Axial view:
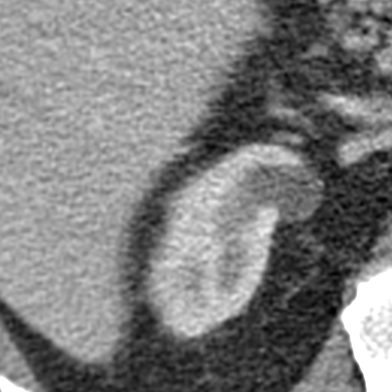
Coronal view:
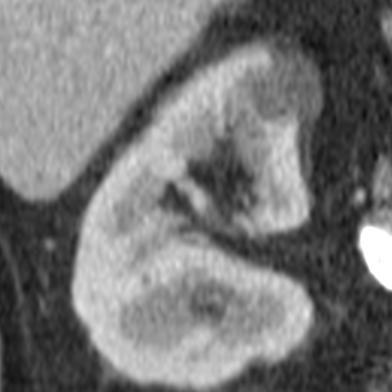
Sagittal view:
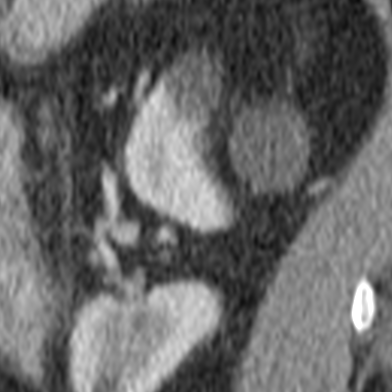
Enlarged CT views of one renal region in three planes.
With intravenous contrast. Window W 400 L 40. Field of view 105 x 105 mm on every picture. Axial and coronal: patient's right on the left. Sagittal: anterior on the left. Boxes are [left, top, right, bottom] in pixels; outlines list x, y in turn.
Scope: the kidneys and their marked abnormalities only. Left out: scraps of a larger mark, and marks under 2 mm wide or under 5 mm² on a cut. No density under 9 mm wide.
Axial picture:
Right kidney tissue: outline [243, 143, 281, 143, 286, 148, 296, 152, 306, 163, 292, 173, 277, 170, 274, 167, 262, 167, 253, 173, 249, 180, 249, 187, 255, 199, 260, 203, 271, 203, 281, 213, 282, 219, 276, 229, 267, 256, 267, 266, 263, 278, 242, 308, 232, 318, 223, 321, 211, 333, 202, 333, 199, 336, 174, 336, 168, 331, 175, 328, 164, 324, 152, 299, 152, 255, 155, 250, 155, 243, 167, 218, 173, 195, 195, 173, 213, 161, 229, 154]; the slice crosses its upper third.
Lesion of the right kidney, anteromedial part, 20 by 16 mm, at [246, 162, 323, 223]; average density 10 HU, lower than the kidney tissue beside it (about 115 HU).
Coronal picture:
Right kidney tissue: outline [244, 43, 258, 43, 279, 50, 274, 61, 272, 74, 261, 77, 252, 85, 250, 95, 258, 110, 263, 114, 278, 115, 295, 110, 298, 112, 300, 120, 308, 118, 312, 120, 303, 161, 312, 207, 311, 215, 305, 217, 296, 226, 281, 233, 260, 234, 241, 226, 236, 215, 237, 208, 252, 202, 245, 195, 247, 186, 238, 166, 239, 158, 232, 145, 217, 143, 213, 144, 206, 154, 199, 155, 193, 162, 191, 169, 170, 187, 168, 191, 171, 197, 166, 202, 173, 207, 174, 216, 166, 235, 191, 239, 199, 244, 213, 245, 228, 256, 251, 267, 279, 273, 304, 285, 311, 306, 311, 326, 286, 357, 259, 364, 247, 372, 233, 376, 210, 391, 174, 388, 161, 384, 149, 384, 141, 379, 125, 378, 112, 369, 94, 338, 83, 325, 71, 287, 76, 249, 88, 213, 88, 206, 117, 169, 120, 163, 119, 157, 146, 130, 176, 89, 186, 83, 196, 71].
Lesion of the right kidney, medial upper third, 19 by 19 mm, at [248, 52, 323, 123].
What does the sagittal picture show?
Right kidney tissue: in two parts, outline [183, 282, 211, 285, 221, 308, 214, 326, 200, 337, 177, 372, 169, 375, 154, 391, 117, 391, 117, 376, 113, 373, 102, 374, 99, 377, 100, 382, 93, 391, 71, 391, 75, 325, 93, 306, 108, 301, 121, 306, 137, 307, 147, 298, 156, 284] and outline [162, 76, 167, 77, 175, 99, 182, 109, 211, 111, 212, 113, 212, 136, 208, 164, 227, 201, 222, 226, 201, 228, 181, 225, 170, 217, 160, 216, 143, 195, 137, 194, 133, 190, 126, 164, 133, 129, 140, 110].
Right renal lesion, at [90, 371, 120, 391]; cut off by the picture's edge. 16 by 13 mm lesion of the right kidney, upper third, at [165, 52, 221, 114]. Lesion of the right kidney, posterior upper third, 29 by 22 mm, at [229, 96, 312, 196].
The lesion at [246, 162, 323, 223] (axial), [248, 52, 323, 123] (coronal) and [165, 52, 221, 114] (sagittal) is one and the same: right kidney, anteromedial upper third, transverse 20 mm, AP 15 mm, craniocaudal 18 mm.